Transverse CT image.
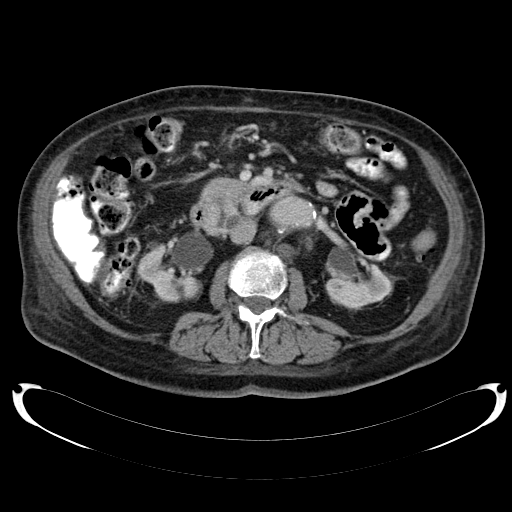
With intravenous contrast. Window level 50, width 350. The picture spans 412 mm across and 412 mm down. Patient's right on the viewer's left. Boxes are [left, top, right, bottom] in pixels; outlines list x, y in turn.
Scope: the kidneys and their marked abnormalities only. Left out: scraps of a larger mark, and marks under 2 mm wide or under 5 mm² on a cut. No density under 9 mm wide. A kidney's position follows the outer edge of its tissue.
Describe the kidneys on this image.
Right kidney tissue: outline [162, 245, 165, 246, 166, 252, 163, 257, 162, 264, 178, 277, 183, 274, 192, 275, 202, 285, 198, 295, 191, 300, 185, 300, 186, 292, 183, 286, 180, 286, 176, 290, 176, 292, 180, 301, 165, 301, 155, 295, 154, 287, 145, 281, 142, 275, 140, 280, 140, 274, 138, 271, 142, 259, 150, 251], cut through its middle third. Left kidney [324, 262, 394, 311].
Abnormality of the right kidney, anterior part, 12 x 8 mm, at [144, 240, 161, 251]. 12 x 8 mm abnormality of the right kidney, posteromedial part, at [175, 285, 187, 301]. Abnormality of the left kidney, at [336, 284, 344, 290]; under 5 mm on this cut.